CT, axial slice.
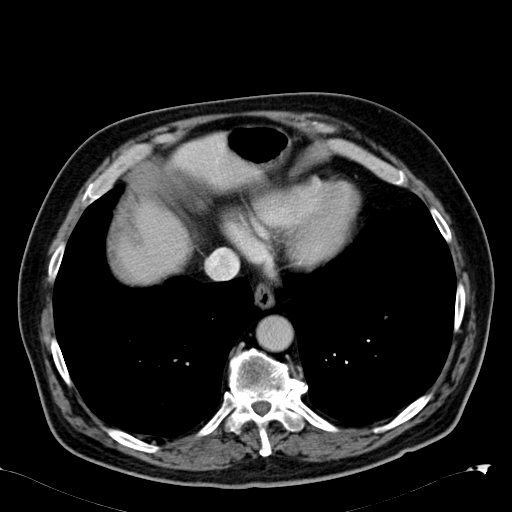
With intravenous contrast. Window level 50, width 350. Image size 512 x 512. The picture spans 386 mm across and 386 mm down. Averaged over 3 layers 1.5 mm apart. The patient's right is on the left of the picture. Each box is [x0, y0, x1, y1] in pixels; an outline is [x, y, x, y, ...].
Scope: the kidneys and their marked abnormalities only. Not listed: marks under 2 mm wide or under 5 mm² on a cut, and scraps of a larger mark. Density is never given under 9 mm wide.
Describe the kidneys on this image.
This slice is about 9 cm above the level of the kidney and shows no kidney.